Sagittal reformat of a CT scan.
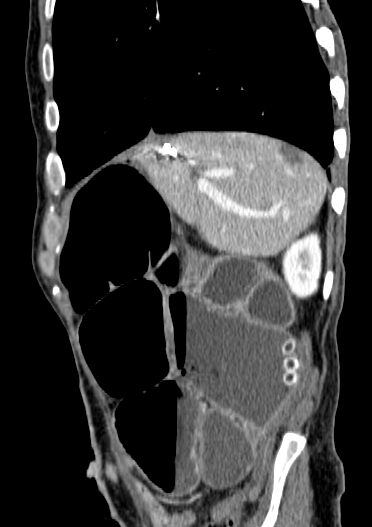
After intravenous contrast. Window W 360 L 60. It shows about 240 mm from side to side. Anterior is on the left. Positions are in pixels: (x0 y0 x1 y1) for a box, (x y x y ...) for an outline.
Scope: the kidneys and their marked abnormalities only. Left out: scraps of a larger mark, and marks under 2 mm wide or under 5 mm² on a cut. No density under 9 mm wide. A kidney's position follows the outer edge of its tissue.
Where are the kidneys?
The right renal parenchyma is at (284 235 323 299).
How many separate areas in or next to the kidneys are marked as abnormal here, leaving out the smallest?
None.
No focal abnormality is marked in the right kidney on this image.